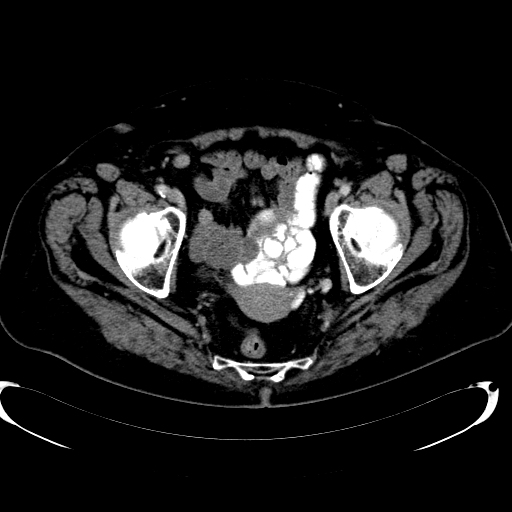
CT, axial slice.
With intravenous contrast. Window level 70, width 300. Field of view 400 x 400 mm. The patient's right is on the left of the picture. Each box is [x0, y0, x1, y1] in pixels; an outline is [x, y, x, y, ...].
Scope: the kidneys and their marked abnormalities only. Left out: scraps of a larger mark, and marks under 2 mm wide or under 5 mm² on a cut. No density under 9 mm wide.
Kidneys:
This slice is about 12 cm below the level of the kidneys and shows no kidney.